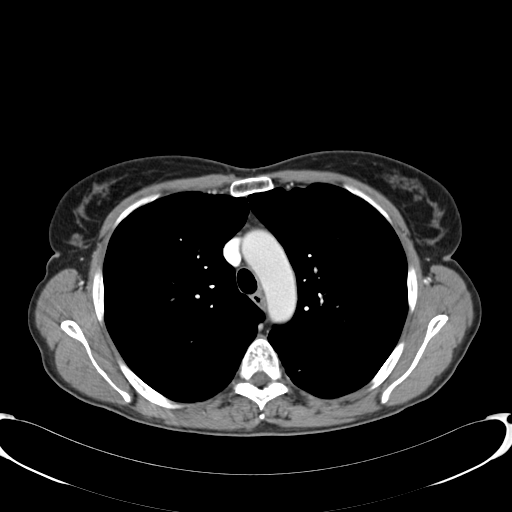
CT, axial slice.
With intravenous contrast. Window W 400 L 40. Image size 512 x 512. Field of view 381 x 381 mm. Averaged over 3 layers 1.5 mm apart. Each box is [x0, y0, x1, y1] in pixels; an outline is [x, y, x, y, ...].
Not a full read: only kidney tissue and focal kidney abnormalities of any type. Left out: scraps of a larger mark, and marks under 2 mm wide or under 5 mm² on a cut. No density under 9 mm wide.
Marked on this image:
The slice lies above the level of the kidneys, by roughly 19 cm; no kidney tissue is cut.